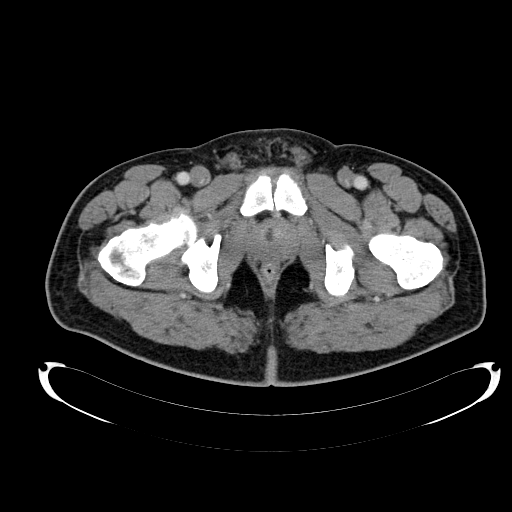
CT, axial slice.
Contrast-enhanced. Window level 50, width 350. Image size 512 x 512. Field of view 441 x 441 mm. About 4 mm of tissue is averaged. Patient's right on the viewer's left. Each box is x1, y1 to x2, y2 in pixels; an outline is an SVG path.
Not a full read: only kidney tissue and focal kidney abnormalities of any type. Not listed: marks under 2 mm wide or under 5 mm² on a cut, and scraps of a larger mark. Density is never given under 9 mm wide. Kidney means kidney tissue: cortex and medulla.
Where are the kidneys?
This slice is roughly 19 cm below the level of the kidneys and shows no kidney.
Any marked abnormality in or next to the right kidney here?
No.
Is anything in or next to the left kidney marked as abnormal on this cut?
No.